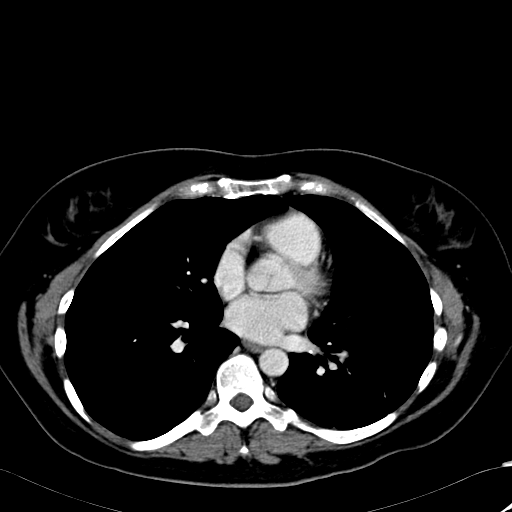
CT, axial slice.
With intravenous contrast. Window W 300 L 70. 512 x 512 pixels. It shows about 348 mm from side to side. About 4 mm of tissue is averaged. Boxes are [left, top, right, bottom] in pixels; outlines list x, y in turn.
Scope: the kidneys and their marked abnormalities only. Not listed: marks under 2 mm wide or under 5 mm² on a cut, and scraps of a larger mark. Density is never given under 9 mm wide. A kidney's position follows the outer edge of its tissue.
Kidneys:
The slice lies above the level of the kidneys, by roughly 11 cm; no kidney tissue is cut.